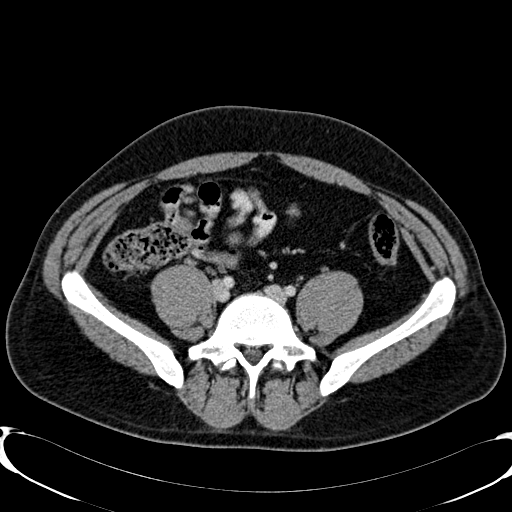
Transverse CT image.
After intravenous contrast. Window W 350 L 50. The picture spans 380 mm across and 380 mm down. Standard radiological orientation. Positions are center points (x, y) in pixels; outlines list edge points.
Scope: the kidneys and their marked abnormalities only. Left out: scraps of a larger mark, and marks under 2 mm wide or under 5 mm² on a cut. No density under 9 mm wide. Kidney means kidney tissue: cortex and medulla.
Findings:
This slice is roughly 9 cm below the level of the kidneys and shows no kidney.